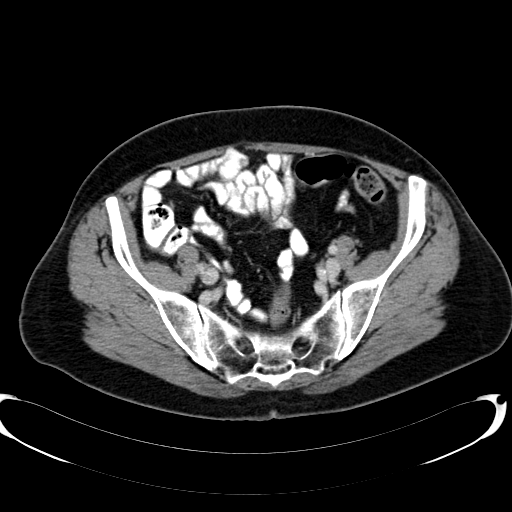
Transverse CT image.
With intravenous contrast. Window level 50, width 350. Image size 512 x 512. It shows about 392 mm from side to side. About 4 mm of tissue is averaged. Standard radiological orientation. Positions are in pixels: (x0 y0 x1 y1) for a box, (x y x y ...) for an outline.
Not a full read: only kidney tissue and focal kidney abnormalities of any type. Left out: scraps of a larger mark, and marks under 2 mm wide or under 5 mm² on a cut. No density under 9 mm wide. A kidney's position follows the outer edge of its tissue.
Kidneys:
No kidney is on this slice, which lies about 9 cm below the level of the kidneys.